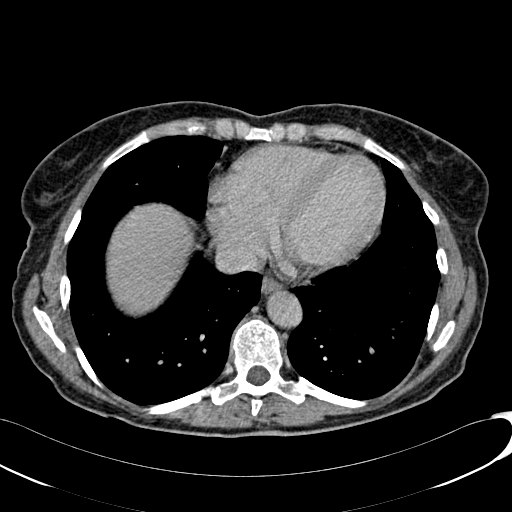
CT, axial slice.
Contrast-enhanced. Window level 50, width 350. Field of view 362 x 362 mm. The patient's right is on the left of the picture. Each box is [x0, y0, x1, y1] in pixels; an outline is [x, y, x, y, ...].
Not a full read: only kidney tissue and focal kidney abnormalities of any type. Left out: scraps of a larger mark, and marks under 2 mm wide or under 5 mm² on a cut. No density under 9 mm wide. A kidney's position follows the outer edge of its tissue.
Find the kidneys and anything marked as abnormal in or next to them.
No kidney is on this slice, which lies about 4 cm above the level of the kidneys.